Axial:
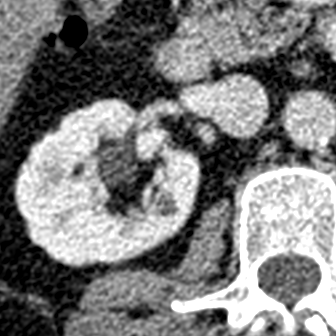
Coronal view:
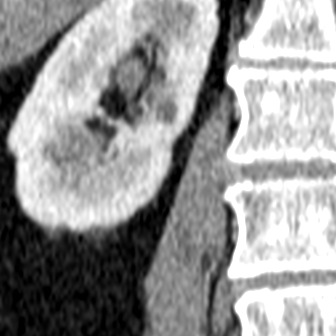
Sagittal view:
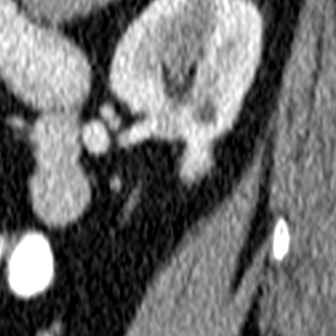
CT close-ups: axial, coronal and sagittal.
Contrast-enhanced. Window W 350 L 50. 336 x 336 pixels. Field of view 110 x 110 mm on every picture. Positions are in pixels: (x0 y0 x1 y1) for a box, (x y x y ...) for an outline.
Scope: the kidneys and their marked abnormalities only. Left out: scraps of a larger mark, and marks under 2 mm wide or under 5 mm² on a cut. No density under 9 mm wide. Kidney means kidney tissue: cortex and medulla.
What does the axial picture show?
The right renal parenchyma is at (14 95 203 268), cut through its interpolar region.
9 mm lesion of the right kidney, medial part, at (154 188 182 218).
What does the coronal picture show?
The right renal parenchyma is at (5 0 222 239).
- Lesion of the right kidney, medial part, 9 mm, at (153 95 181 127).
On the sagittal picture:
Right kidney (108 0 265 170) (cut off by the picture's edge).
9 mm lesion of the right kidney, at (190 96 220 127).
Axial (154 188 182 218), coronal (153 95 181 127) and sagittal (190 96 220 127) show the same lesion: right kidney, medial part, at the junction of the interpolar region and upper pole, 8 mm wide, 9 mm deep and 9 mm tall on these cuts.